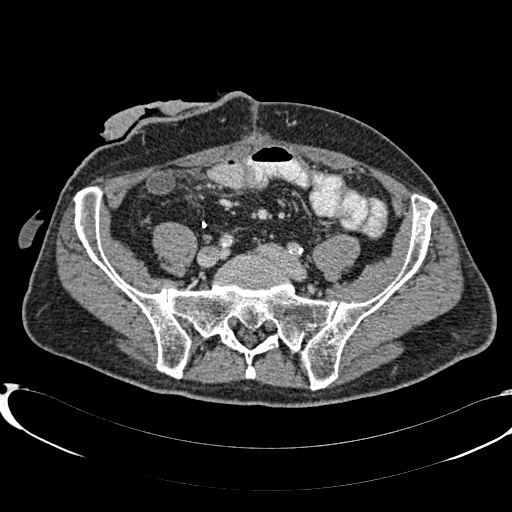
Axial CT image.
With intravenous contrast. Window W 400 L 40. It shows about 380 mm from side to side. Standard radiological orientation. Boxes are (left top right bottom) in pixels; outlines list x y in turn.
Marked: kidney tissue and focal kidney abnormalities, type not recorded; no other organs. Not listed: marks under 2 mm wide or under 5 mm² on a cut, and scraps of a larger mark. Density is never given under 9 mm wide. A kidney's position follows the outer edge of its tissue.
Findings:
This slice is about 5 cm below the level of the kidney and shows no kidney.